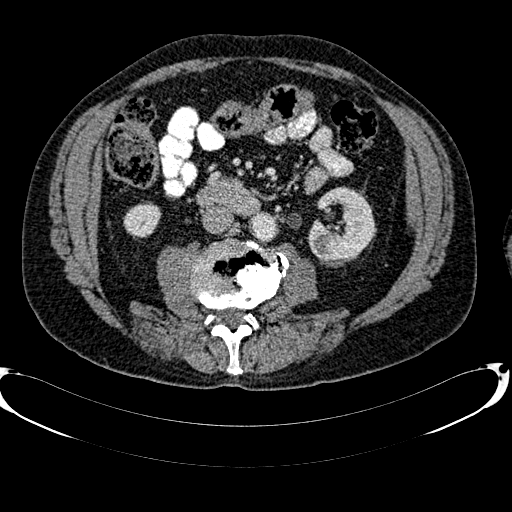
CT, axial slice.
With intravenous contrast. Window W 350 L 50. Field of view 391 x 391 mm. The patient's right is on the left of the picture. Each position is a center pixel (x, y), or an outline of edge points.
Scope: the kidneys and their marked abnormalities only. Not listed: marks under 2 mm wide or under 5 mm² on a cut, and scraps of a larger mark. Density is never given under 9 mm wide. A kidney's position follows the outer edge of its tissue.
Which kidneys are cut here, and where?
Right kidney tissue: outline (140, 204) (152, 204) (153, 206) (156, 206) (158, 210) (161, 212) (160, 223) (158, 224) (155, 232) (151, 236) (148, 237) (132, 236) (128, 232) (126, 226) (124, 225) (124, 219) (126, 218) (127, 213) (132, 208) (139, 206); the slice crosses its lower third. Left kidney tissue: outline (337, 188) (348, 188) (354, 190) (368, 202) (375, 220) (375, 234) (371, 242) (355, 258) (348, 260) (340, 265) (331, 265) (330, 262) (335, 261) (343, 254) (343, 244) (337, 235) (342, 235) (346, 231) (347, 225) (346, 220) (344, 219) (346, 214) (346, 209) (341, 204) (338, 203) (320, 209) (319, 202) (323, 195).
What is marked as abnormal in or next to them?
- Abnormality of the left kidney, posteromedial part, 29 by 25 mm, at center (325, 245); average density 85 HU, hypodense to the adjacent parenchyma (115 HU).
No abnormality is recorded in the right kidney on this cut.